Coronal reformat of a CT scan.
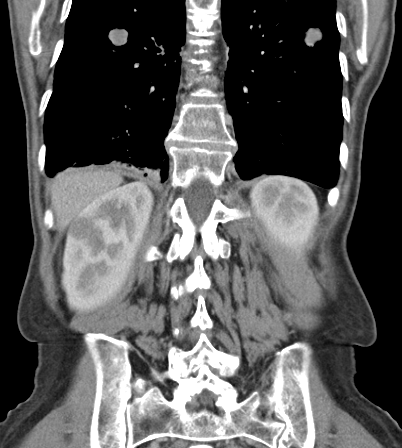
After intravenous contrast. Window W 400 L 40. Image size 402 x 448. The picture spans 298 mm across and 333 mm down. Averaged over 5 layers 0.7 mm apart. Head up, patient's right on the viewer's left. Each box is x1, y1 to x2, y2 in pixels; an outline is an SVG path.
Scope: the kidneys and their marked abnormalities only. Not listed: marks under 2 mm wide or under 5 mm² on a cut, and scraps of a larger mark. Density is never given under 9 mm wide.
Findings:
Right kidney tissue: outline M137 181L146 183L148 185L152 193L153 204L143 241L136 253L133 263L128 272L127 279L118 294L105 305L95 308L88 312H76L70 308L66 299V294L62 287L65 267L67 236L71 233L76 239L85 240L92 248V252L94 254H96L104 245L105 241L102 238L103 232L90 218H78V214L82 209L97 197L117 187Z. Left kidney x1=248 y1=173 x2=321 y2=262.
30 mm abnormality of the right kidney, lateral mid portion, outline M83 217L91 218L97 223L100 229L103 231L102 237L105 240V243L100 252L96 255H93L91 252V248L83 240L75 239L69 232L72 223L76 219Z; about 65 HU inside, hypodense to the adjacent parenchyma (130 HU).
No abnormality is recorded in the left kidney on this cut.